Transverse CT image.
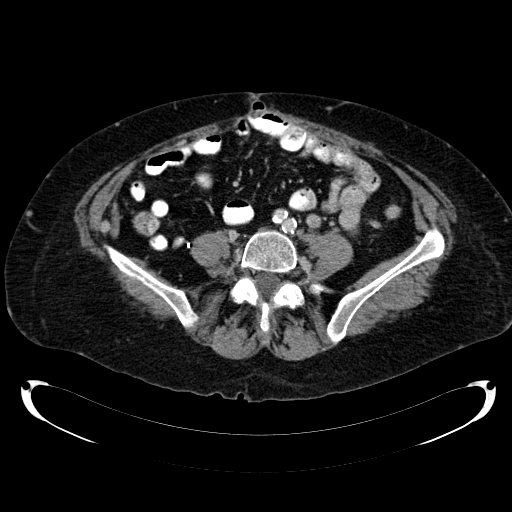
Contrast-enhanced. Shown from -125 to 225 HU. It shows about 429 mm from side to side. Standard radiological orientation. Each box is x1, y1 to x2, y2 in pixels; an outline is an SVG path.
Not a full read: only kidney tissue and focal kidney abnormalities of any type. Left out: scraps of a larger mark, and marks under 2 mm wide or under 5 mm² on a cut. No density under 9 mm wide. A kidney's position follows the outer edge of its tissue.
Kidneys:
This slice is about 4 cm below the level of the kidney and shows no kidney.